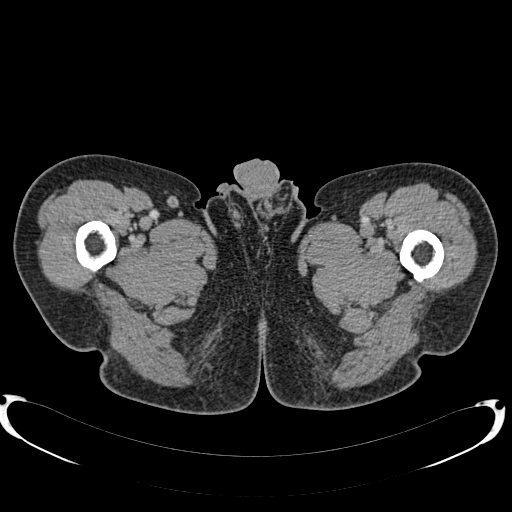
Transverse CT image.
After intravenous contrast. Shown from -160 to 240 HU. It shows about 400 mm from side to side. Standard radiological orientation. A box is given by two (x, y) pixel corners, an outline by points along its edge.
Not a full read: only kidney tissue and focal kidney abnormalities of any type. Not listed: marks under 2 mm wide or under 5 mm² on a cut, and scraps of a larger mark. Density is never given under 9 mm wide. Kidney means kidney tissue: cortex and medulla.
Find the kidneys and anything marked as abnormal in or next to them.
The slice lies below the level of the kidneys, by about 26 cm; no kidney tissue is cut.